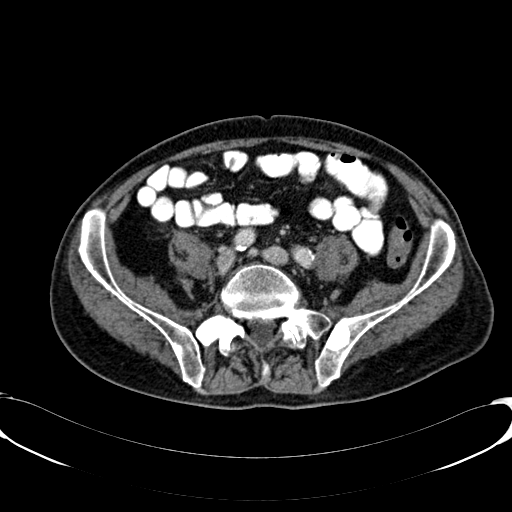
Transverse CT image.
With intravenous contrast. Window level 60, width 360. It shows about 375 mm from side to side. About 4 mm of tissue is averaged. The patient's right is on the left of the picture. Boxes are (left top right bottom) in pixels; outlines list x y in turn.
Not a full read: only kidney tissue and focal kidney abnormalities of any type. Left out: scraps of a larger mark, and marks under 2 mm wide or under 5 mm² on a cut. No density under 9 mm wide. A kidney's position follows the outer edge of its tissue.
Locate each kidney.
The slice lies below the level of the kidneys, by roughly 6 cm; no kidney tissue is cut.
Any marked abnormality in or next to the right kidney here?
No.
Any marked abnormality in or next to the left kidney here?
No.